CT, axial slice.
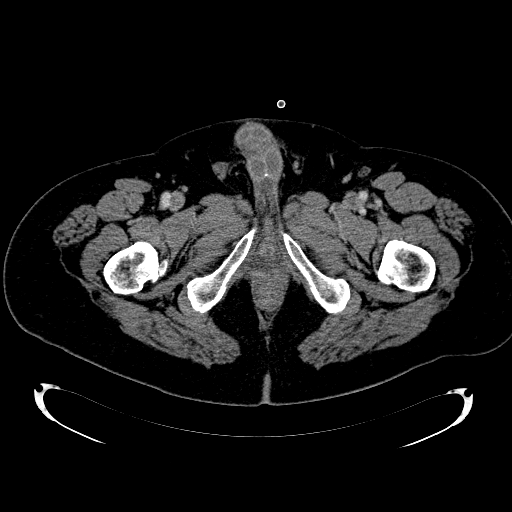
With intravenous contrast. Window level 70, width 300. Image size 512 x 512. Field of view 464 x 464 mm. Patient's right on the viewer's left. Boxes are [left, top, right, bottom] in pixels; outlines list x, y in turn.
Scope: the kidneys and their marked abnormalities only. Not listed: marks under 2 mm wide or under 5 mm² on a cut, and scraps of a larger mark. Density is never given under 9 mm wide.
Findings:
The slice lies below the level of the kidneys, by about 24 cm; no kidney tissue is cut.